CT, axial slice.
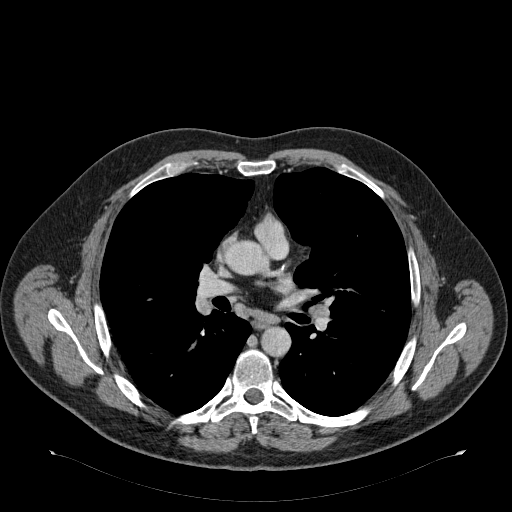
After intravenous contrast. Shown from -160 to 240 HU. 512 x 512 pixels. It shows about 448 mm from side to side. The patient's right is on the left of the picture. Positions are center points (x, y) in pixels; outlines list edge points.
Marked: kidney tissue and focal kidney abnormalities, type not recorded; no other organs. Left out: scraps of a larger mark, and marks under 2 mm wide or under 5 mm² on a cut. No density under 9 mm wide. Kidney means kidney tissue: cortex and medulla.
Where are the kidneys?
The slice lies above the level of the kidneys, by roughly 15 cm; no kidney tissue is cut.
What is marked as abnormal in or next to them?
None.